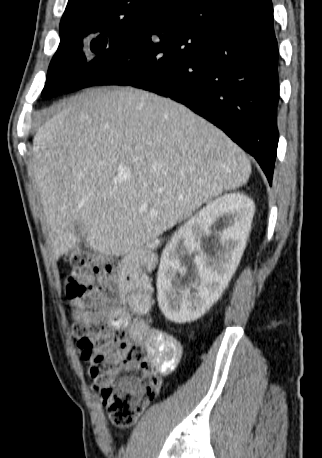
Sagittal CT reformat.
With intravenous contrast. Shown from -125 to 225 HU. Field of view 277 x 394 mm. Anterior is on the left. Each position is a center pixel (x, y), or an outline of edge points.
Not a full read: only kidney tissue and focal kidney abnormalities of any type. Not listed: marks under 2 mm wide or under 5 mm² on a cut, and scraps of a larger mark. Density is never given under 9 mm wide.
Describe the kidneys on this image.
Right kidney tissue: outline (234, 192) (243, 193) (252, 200) (254, 204) (253, 221) (251, 223) (250, 232) (246, 245) (242, 252) (241, 261) (236, 267) (227, 289) (221, 295) (219, 300) (203, 317) (195, 322) (187, 322) (185, 324) (176, 324) (174, 322) (170, 322) (163, 315) (159, 305) (159, 301) (157, 299) (157, 282) (163, 249) (167, 245) (172, 235) (194, 214) (196, 214) (198, 211) (213, 200) (222, 197) (228, 193).